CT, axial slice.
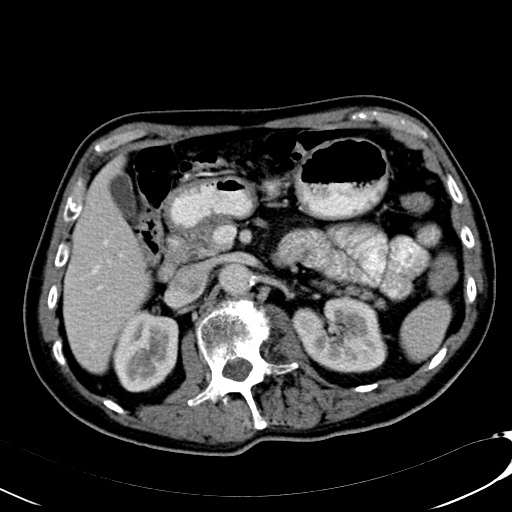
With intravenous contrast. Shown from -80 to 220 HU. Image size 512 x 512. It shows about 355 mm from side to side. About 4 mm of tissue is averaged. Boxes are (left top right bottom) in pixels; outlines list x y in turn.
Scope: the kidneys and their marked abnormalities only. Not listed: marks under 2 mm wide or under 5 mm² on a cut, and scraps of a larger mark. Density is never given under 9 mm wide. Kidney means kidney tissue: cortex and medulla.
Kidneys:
Right kidney (113 311 181 394), at the level of its upper pole. The left renal parenchyma is at (291 297 387 373), cut through its interpolar region.
No abnormality is recorded in either kidney on this cut.